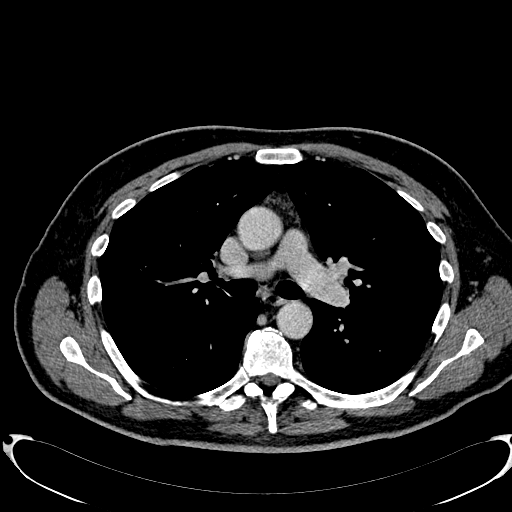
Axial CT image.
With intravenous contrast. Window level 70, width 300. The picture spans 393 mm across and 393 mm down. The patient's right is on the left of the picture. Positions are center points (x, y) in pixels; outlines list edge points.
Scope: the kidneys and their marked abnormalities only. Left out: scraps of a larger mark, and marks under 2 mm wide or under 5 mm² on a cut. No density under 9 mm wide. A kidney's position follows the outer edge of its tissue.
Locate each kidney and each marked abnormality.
No kidney is on this slice, which lies roughly 18 cm above the level of the kidneys.